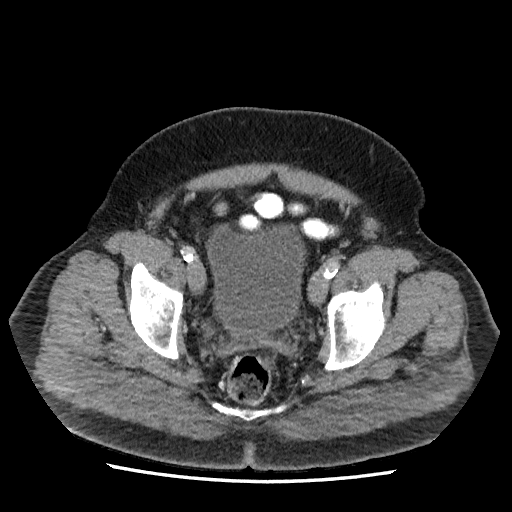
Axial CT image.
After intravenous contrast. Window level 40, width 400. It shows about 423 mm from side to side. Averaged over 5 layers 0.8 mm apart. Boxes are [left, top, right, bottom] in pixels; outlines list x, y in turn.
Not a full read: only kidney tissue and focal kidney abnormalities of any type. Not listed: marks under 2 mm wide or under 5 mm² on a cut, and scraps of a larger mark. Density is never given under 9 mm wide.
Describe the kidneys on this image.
This slice is about 11 cm below the level of the kidneys and shows no kidney.